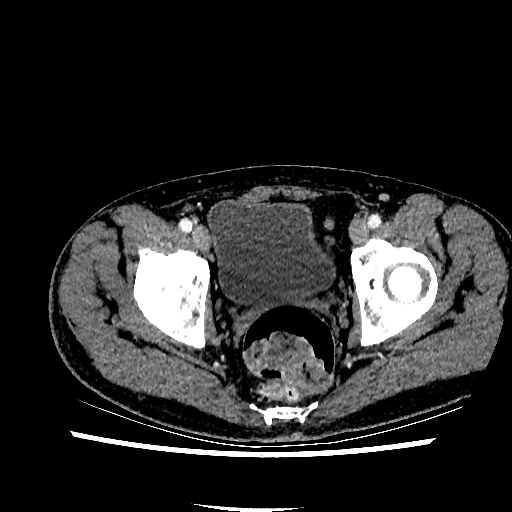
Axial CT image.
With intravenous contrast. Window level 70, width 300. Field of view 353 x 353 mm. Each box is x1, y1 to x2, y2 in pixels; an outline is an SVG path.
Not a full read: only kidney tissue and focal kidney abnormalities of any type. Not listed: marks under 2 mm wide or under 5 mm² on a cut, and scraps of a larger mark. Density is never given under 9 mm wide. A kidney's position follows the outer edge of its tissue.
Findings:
The slice lies below the level of the kidneys, by roughly 16 cm; no kidney tissue is cut.